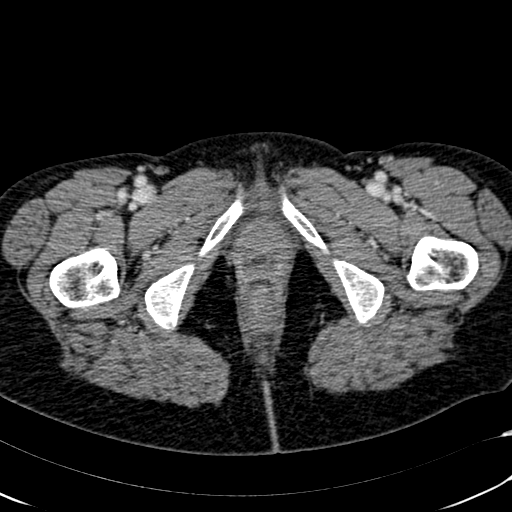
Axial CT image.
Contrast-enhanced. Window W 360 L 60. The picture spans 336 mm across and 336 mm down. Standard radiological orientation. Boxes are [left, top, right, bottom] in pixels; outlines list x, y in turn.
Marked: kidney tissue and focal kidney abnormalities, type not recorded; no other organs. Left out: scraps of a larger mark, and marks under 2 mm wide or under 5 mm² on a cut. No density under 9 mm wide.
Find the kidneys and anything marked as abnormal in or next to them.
The slice lies below the level of the kidneys, by about 20 cm; no kidney tissue is cut.